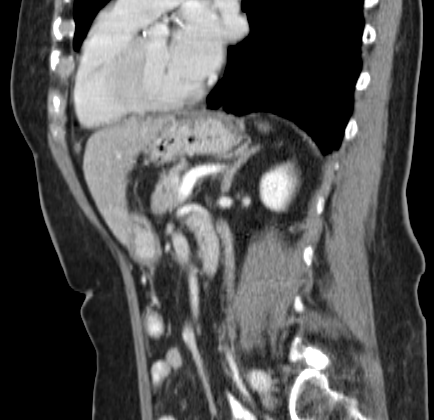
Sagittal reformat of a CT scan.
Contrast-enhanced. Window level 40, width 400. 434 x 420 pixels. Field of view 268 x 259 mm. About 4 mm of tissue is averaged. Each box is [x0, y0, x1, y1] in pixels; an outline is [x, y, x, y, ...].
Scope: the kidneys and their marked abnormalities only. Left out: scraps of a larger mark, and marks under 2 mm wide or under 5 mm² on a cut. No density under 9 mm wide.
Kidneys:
Left kidney tissue: outline [281, 165, 292, 166, 295, 175, 295, 190, 285, 208, 282, 211, 277, 212, 268, 208, 262, 202, 260, 198, 260, 183, 263, 176, 266, 173].
The left kidney shows no marked focal lesion here.